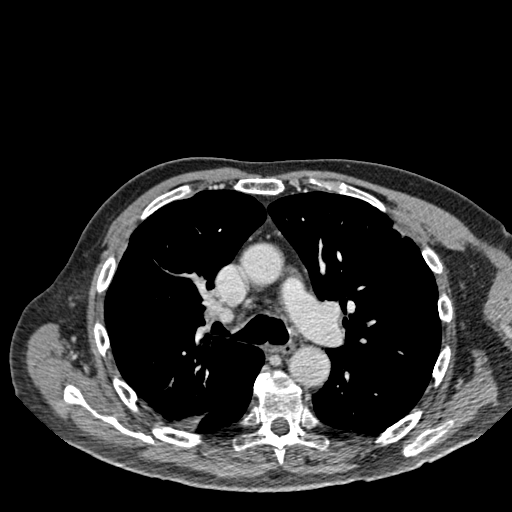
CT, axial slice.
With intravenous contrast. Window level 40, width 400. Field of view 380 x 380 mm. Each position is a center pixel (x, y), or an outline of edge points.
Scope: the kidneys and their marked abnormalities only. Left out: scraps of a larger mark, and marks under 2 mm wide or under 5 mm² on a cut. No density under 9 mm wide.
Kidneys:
No kidney is on this slice, which lies about 17 cm above the level of the kidney.